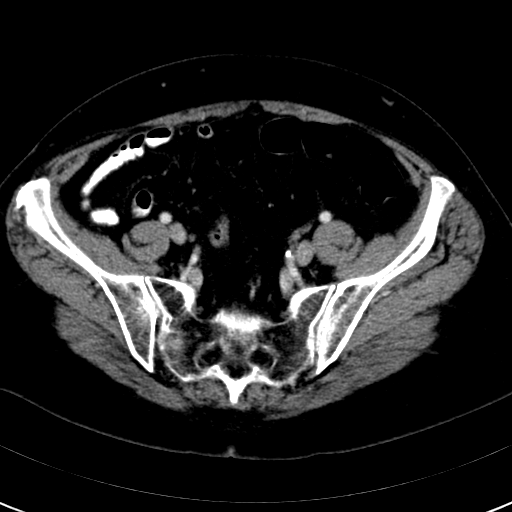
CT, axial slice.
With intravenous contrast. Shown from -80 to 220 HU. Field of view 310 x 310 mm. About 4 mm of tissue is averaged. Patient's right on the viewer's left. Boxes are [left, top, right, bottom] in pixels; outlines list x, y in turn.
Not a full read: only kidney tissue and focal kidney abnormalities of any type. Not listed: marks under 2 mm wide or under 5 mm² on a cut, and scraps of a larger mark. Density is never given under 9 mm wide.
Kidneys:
This slice is roughly 12 cm below the level of the kidneys and shows no kidney.